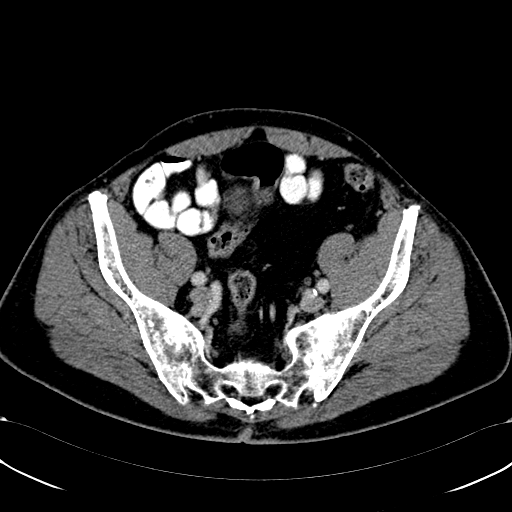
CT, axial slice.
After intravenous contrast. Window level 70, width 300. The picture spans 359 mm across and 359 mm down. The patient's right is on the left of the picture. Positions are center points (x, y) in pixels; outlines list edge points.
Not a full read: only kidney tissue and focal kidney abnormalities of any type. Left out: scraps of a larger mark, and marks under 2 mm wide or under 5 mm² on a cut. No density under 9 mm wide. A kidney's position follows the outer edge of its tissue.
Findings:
This slice is about 9 cm below the level of the kidneys and shows no kidney.